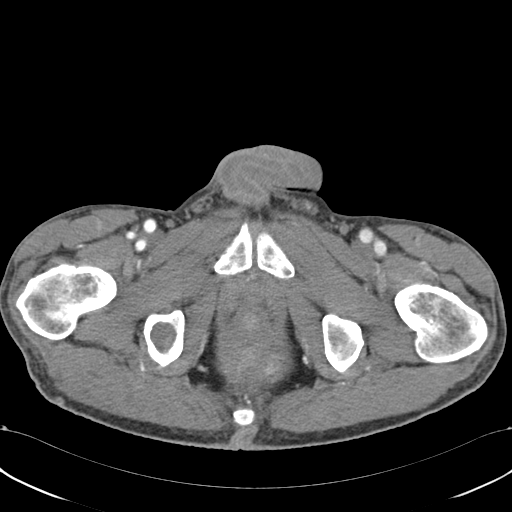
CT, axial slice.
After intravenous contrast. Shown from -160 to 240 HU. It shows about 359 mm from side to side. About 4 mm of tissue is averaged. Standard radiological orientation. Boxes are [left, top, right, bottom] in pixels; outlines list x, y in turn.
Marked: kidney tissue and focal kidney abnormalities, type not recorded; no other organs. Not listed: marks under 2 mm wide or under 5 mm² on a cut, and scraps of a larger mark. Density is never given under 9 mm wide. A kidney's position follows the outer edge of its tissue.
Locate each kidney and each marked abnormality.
The slice lies below the level of the kidney, by about 19 cm; no kidney tissue is cut.